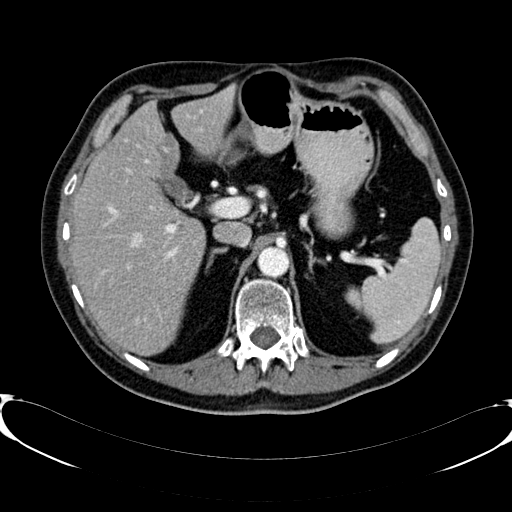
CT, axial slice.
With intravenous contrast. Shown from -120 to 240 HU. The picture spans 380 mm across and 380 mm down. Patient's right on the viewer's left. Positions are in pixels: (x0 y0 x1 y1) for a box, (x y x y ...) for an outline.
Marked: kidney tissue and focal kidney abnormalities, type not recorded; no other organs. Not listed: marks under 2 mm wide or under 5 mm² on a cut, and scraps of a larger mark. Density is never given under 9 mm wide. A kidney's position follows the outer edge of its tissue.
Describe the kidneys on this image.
No kidney is on this slice, which lies less than 3 cm above the level of the kidneys.